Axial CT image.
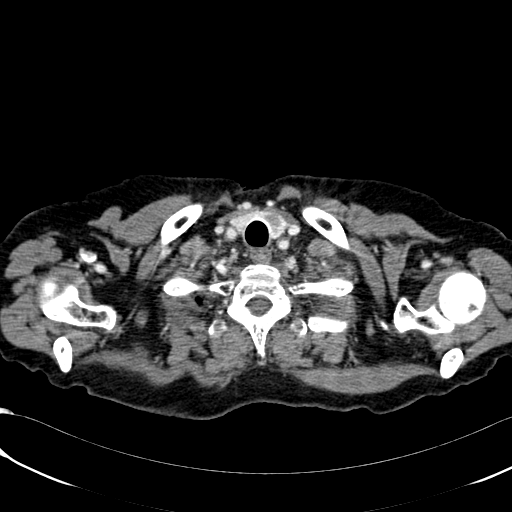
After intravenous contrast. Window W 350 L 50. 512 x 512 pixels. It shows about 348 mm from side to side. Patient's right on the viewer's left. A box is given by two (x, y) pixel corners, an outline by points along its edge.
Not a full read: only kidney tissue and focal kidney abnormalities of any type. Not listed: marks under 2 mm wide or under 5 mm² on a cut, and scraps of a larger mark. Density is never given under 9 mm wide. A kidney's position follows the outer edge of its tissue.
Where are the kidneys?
No kidney is on this slice, which lies about 26 cm above the level of the kidneys.
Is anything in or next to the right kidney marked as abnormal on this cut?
No.
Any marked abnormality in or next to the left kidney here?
No.